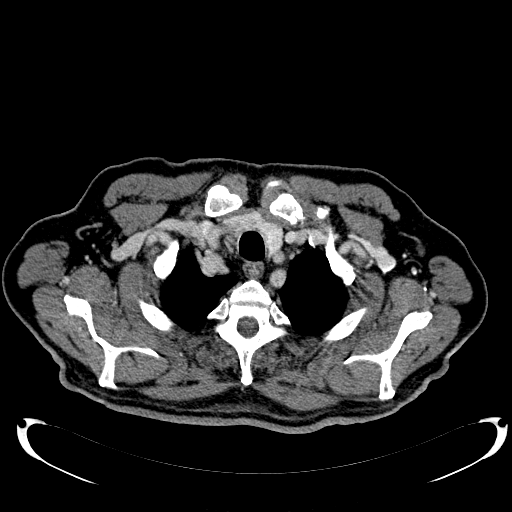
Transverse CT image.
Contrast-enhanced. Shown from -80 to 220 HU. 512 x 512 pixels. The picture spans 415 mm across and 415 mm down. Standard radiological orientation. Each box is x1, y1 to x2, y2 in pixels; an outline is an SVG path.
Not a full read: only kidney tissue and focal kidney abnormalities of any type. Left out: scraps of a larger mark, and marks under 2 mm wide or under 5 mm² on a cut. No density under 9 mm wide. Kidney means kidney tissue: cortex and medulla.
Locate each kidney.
This slice is roughly 28 cm above the level of the kidneys and shows no kidney.
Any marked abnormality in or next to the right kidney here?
No.
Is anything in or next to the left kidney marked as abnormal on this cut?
No.